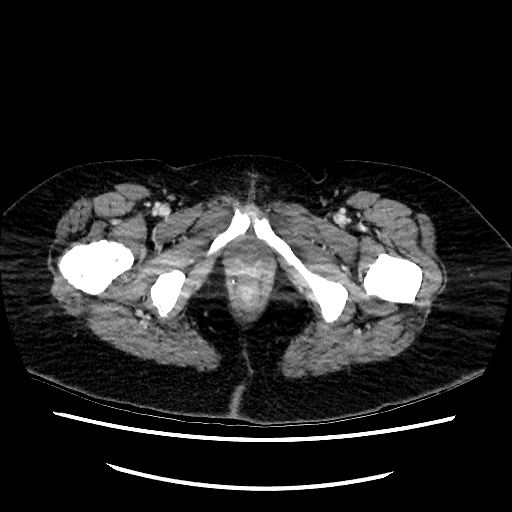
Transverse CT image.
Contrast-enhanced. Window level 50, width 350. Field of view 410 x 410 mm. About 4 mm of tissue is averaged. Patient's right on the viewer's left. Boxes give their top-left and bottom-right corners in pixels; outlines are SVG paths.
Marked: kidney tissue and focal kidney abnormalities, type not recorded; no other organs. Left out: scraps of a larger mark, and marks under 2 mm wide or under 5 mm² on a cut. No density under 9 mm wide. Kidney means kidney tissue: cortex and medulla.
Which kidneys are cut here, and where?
The slice lies below the level of the kidneys, by roughly 17 cm; no kidney tissue is cut.
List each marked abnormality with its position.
None.